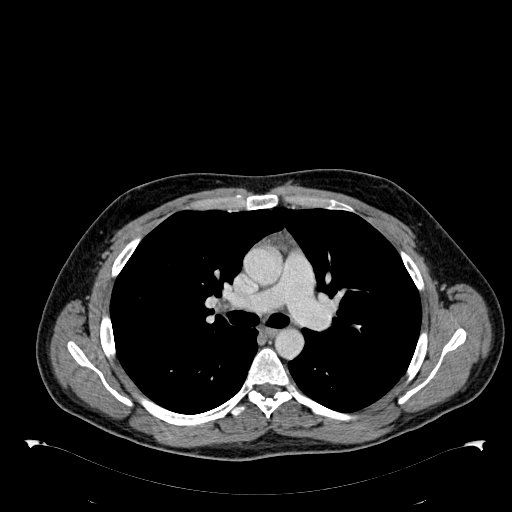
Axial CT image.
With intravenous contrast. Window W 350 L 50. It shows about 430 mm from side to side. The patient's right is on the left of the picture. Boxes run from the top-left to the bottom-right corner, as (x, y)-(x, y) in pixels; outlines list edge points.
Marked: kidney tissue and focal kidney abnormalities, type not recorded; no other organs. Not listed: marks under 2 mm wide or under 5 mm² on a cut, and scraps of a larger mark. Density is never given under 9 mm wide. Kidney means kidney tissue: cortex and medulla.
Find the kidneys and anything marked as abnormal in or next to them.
No kidney is on this slice, which lies about 17 cm above the level of the kidneys.